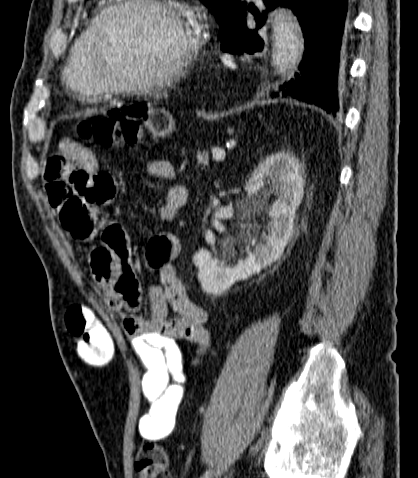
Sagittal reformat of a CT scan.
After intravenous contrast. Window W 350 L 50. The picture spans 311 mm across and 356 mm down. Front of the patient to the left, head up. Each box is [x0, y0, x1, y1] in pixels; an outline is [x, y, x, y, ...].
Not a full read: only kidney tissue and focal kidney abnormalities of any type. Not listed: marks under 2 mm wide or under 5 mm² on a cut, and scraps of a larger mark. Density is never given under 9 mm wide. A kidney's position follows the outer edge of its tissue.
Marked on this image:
Left kidney [191, 149, 306, 296].
No focal abnormality is marked in the left kidney on this image.